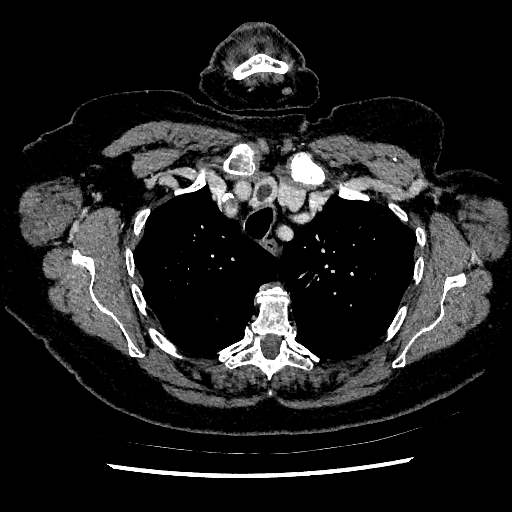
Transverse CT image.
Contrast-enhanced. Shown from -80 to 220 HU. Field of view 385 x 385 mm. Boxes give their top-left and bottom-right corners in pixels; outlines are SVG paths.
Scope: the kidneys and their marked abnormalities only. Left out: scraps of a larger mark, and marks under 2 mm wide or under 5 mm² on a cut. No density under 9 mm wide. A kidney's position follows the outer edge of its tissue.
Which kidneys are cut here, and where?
No kidney is on this slice, which lies about 16 cm above the level of the kidneys.
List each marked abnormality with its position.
None.